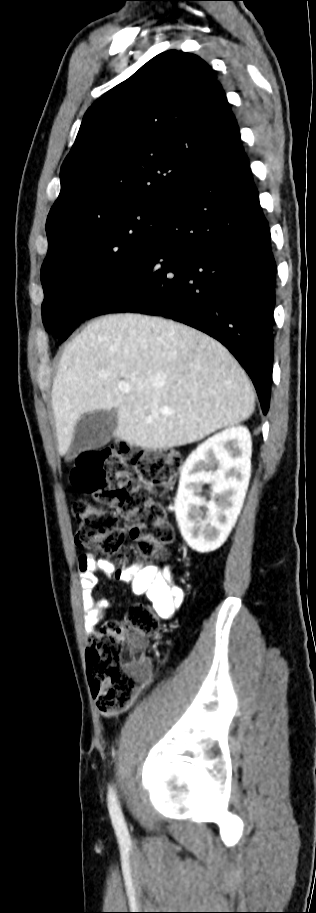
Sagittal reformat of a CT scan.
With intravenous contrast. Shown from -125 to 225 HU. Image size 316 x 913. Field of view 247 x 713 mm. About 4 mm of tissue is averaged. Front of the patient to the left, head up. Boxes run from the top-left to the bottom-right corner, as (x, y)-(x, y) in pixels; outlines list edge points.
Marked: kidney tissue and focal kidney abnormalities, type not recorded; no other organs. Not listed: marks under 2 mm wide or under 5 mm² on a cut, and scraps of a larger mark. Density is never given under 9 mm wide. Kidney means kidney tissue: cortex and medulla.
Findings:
Right kidney tissue: outline (234, 426) (242, 426) (247, 429) (250, 432) (252, 440) (251, 472) (247, 492) (234, 527) (224, 543) (210, 552) (200, 553) (190, 547) (182, 534) (181, 527) (177, 519) (174, 502) (177, 497) (179, 476) (181, 469) (187, 459) (202, 442).
No abnormality is recorded in the right kidney on this cut.